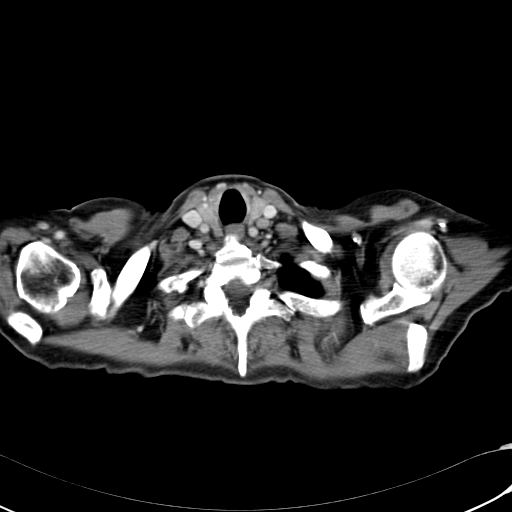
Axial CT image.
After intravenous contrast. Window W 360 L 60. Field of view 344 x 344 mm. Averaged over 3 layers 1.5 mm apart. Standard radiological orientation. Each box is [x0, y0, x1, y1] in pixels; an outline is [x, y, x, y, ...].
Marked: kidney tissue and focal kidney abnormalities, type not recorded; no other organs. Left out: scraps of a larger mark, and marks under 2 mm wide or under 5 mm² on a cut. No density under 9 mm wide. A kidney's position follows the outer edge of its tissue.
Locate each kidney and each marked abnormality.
The slice lies above the level of the kidneys, by roughly 24 cm; no kidney tissue is cut.